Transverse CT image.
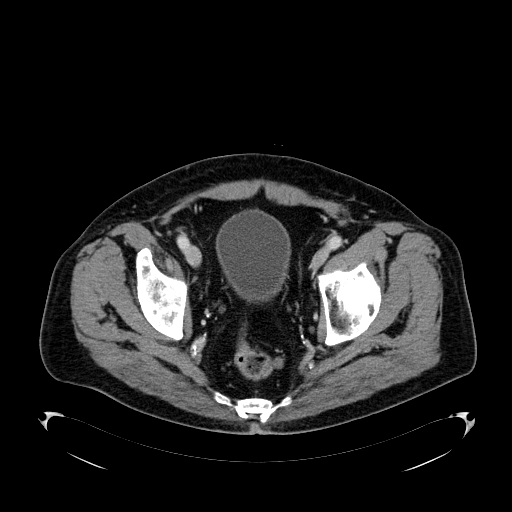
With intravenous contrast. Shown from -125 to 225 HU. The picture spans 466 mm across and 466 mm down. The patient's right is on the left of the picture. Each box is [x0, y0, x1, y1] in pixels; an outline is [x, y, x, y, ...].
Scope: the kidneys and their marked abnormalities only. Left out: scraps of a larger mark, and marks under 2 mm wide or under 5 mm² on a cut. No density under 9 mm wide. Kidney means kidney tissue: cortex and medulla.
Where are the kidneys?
No kidney is on this slice, which lies roughly 17 cm below the level of the kidneys.
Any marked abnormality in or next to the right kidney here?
No.
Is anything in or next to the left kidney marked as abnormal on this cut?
No.